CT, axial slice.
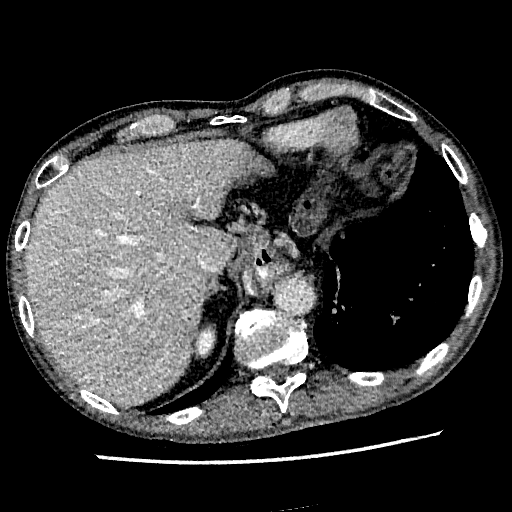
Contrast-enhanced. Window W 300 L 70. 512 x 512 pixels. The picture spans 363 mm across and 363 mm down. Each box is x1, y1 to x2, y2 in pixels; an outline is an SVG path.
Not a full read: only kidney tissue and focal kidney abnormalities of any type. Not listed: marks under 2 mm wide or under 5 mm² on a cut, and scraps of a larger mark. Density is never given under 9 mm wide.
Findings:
The right renal parenchyma is at x1=193 y1=325 x2=216 y2=357, at the level of its upper pole. The left kidney is not seen on this cut.
No focal lesion is recorded in the right kidney on this cut.